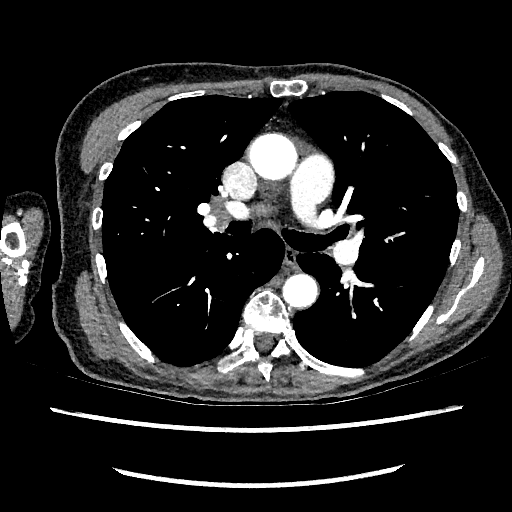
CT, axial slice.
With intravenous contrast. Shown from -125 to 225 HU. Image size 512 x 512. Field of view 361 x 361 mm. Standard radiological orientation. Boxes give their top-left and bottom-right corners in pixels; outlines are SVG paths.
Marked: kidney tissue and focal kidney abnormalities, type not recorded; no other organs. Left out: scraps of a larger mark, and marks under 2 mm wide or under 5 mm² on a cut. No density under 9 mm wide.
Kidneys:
This slice is roughly 11 cm above the level of the kidneys and shows no kidney.